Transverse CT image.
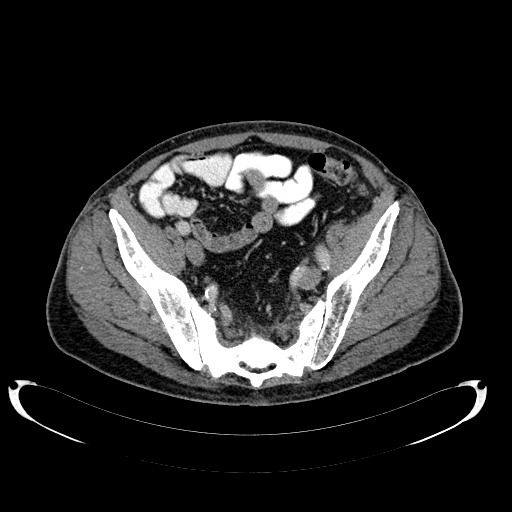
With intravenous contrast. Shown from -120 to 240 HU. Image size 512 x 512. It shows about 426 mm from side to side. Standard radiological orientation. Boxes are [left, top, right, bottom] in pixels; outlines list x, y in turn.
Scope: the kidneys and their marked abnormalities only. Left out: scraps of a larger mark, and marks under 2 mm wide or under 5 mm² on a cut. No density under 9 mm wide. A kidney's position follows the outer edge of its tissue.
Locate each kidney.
This slice is about 9 cm below the level of the kidneys and shows no kidney.
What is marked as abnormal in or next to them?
None.